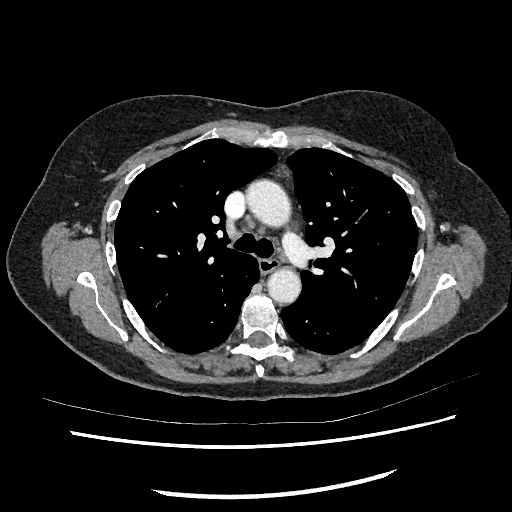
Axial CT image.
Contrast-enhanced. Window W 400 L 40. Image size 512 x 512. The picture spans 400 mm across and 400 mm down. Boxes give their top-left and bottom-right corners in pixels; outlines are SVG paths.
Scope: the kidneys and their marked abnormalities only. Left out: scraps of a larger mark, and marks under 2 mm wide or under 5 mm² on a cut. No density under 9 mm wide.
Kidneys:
This slice is roughly 15 cm above the level of the kidneys and shows no kidney.